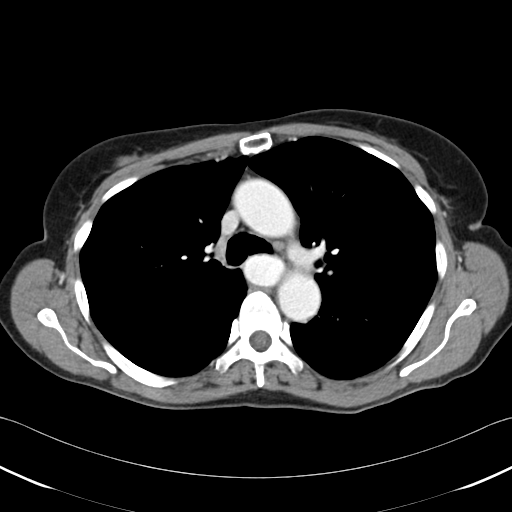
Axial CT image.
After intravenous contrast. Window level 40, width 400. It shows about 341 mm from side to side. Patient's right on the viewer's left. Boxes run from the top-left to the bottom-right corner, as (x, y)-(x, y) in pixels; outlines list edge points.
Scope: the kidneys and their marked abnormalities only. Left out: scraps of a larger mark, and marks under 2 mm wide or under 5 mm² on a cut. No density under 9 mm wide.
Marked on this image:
The slice lies above the level of the kidneys, by roughly 14 cm; no kidney tissue is cut.